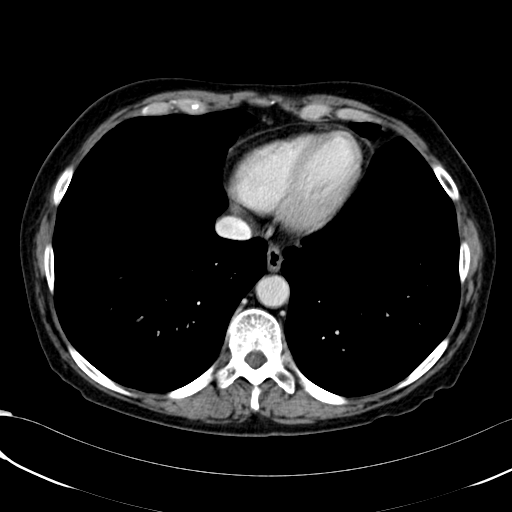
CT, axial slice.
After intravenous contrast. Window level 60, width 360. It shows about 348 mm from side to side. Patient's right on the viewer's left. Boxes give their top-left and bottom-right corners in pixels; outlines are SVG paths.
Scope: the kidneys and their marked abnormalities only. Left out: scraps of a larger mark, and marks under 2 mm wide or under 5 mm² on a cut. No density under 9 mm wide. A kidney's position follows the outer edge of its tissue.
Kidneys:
This slice is roughly 6 cm above the level of the kidneys and shows no kidney.